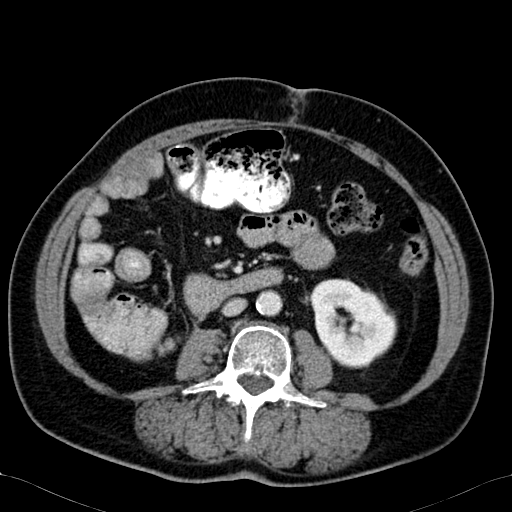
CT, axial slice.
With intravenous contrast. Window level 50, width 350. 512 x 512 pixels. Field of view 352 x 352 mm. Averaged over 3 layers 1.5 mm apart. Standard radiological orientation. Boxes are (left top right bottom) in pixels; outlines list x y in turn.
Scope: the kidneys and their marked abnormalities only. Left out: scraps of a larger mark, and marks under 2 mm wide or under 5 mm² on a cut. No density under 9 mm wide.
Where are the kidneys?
There is no right kidney. Left kidney tissue: (310 277 398 368), at the level of its lower pole.
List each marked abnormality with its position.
The left kidney shows no marked focal abnormality here.